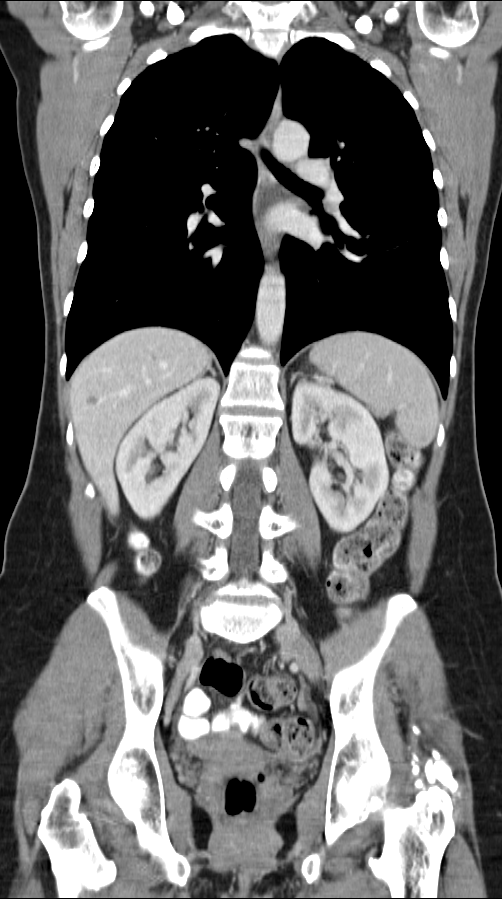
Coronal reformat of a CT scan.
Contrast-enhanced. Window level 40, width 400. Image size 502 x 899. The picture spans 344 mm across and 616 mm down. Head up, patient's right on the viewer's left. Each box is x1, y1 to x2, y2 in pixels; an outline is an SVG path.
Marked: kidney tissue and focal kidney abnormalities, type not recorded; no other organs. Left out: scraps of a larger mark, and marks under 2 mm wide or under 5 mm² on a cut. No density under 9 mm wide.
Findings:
Right kidney tissue: x1=115 y1=374 x2=222 y2=522. The left renal parenchyma is at x1=290 y1=379 x2=391 y2=536.
No focal abnormality is marked in either kidney on this image.